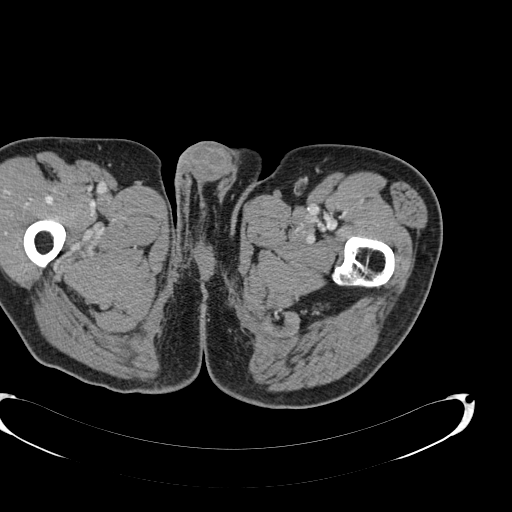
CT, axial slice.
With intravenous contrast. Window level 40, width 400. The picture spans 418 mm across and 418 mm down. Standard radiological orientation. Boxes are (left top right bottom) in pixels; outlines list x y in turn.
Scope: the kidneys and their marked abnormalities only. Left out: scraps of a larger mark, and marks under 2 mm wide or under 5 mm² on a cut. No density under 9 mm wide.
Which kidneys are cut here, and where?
No kidney is on this slice, which lies about 23 cm below the level of the kidneys.
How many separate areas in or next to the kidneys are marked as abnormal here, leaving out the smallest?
None.